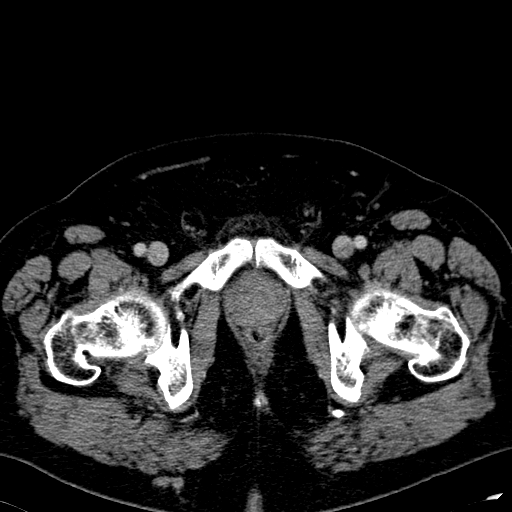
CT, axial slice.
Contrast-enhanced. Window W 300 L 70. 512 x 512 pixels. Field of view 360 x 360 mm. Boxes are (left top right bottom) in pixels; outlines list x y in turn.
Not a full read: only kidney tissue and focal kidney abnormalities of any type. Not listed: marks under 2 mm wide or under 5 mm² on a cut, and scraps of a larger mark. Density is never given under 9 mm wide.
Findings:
The slice lies below the level of the kidneys, by about 21 cm; no kidney tissue is cut.